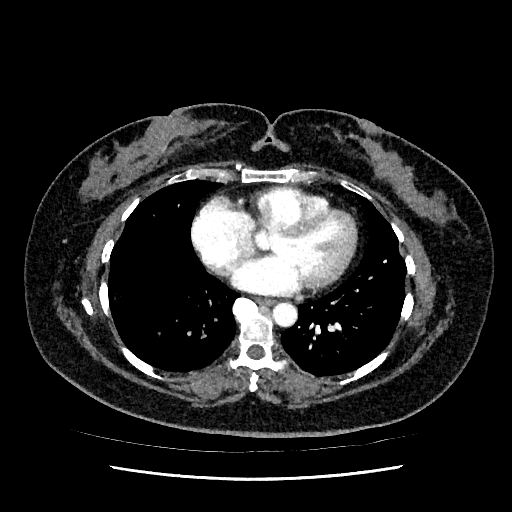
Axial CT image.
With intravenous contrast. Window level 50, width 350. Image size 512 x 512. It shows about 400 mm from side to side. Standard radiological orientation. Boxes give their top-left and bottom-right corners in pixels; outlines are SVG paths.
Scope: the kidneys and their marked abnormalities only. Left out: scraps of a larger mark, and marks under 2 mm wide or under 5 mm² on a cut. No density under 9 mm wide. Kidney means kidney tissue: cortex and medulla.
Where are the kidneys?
The slice lies above the level of the kidneys, by roughly 9 cm; no kidney tissue is cut.
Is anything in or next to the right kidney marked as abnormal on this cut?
No.
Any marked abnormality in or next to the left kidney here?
No.